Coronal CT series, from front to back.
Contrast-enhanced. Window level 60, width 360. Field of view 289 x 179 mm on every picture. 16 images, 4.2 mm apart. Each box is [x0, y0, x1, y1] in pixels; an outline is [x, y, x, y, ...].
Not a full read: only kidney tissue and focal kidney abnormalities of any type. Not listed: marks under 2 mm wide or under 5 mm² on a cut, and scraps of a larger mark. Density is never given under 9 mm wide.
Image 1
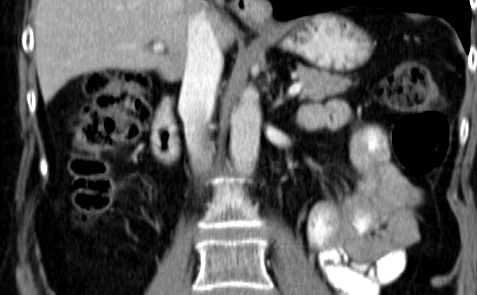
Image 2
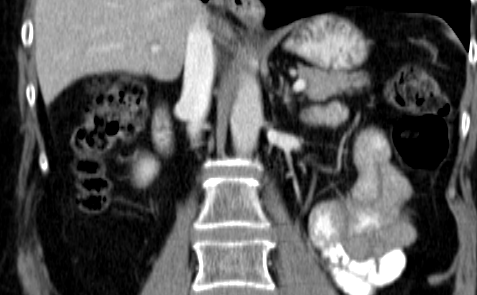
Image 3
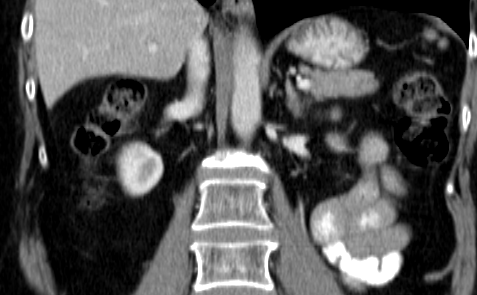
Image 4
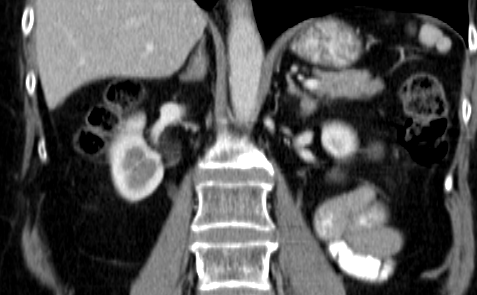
The right kidney comes into view on image 2. Left kidney: first seen on image 4. On image 2, right kidney [133, 156, 158, 187]. Images 1 to 4: no lesion recorded.
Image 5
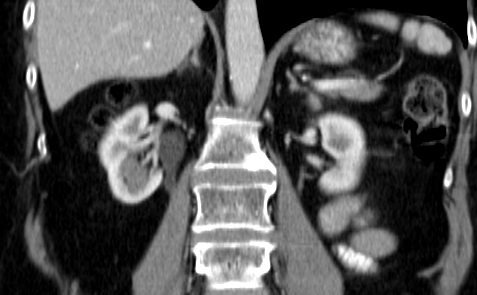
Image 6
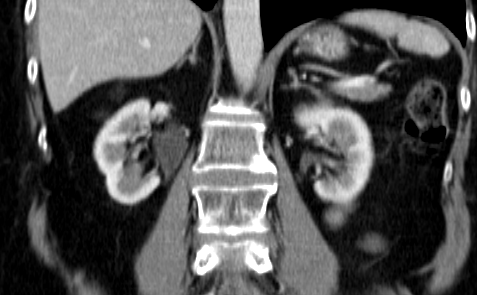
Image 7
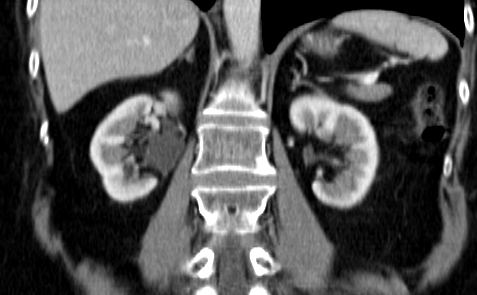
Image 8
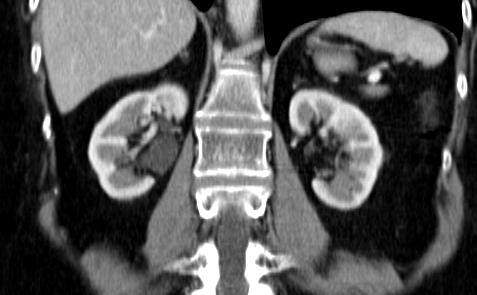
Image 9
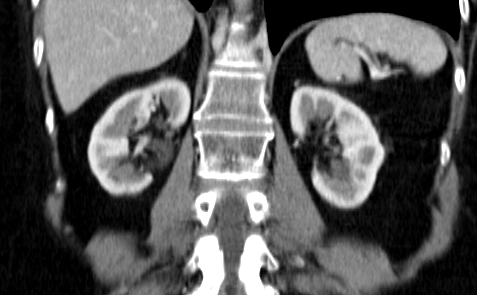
Image 6: right kidney [93, 99, 161, 208] and left kidney [295, 105, 374, 203].
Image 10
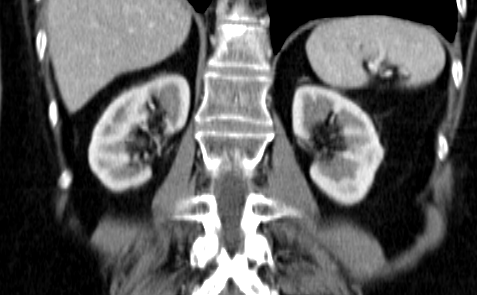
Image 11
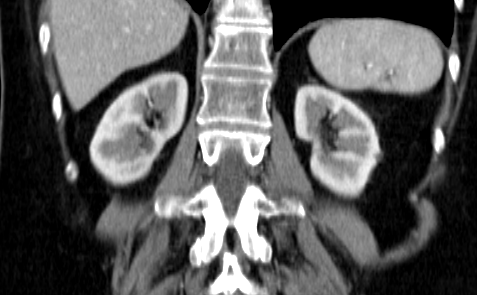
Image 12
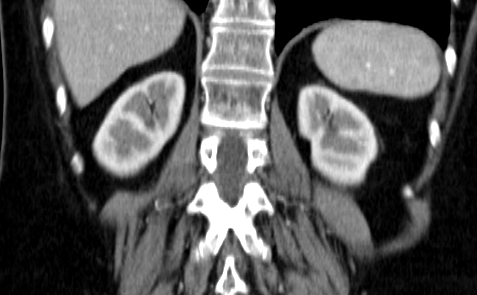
On image 11, right kidney [88, 68, 189, 185] and left kidney [293, 80, 382, 195]. 0.6 x 0.5 cm lesion of the left kidney, lateral part, at the junction of the lower third and middle third, on image 11 at [373, 153, 384, 163].
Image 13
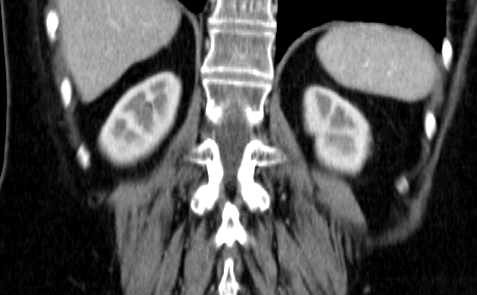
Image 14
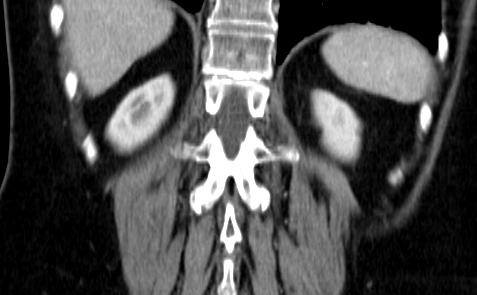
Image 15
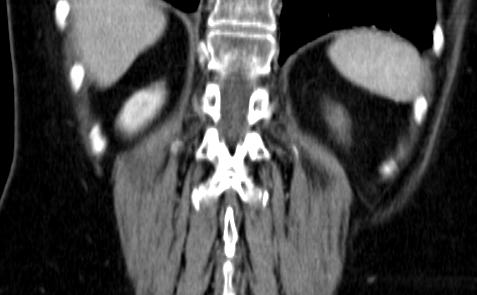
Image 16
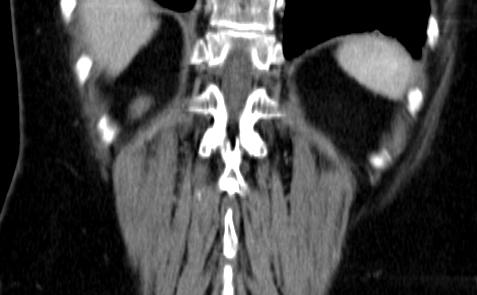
On image 15, right kidney [118, 85, 164, 133]. Images 13 to 16: no lesion recorded. Left kidney: last seen on image 14. Right kidney: last seen on image 15.
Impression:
Right kidney: about 9 cm long, about 80 mL of kidney tissue, no marked lesions.
The left kidney measures about 8.5 cm from pole to pole (tissue volume about 70 mL), with one marked lesion.